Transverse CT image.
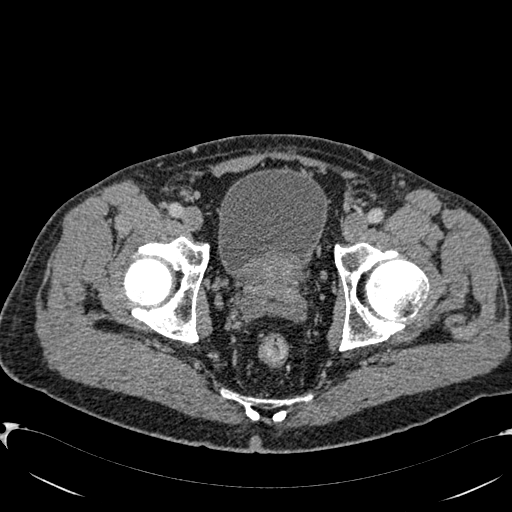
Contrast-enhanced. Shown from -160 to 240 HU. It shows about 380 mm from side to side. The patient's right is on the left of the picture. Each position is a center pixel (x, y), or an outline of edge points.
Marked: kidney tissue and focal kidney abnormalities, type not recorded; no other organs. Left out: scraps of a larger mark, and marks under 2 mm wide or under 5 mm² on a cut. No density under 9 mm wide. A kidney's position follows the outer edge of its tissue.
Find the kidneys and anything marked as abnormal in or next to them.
The slice lies below the level of the kidney, by roughly 17 cm; no kidney tissue is cut.